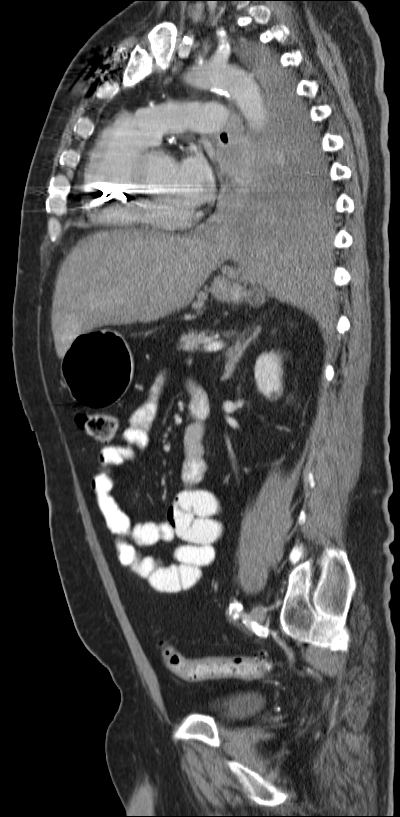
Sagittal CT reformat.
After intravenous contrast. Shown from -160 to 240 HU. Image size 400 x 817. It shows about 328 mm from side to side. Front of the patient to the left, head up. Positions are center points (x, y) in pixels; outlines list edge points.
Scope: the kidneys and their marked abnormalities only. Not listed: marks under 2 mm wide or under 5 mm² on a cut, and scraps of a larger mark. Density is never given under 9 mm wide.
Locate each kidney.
Left kidney tissue: outline (264, 353) (275, 353) (280, 359) (282, 370) (281, 393) (274, 391) (269, 396) (269, 398) (263, 396) (258, 391) (255, 380) (256, 362) (258, 357).
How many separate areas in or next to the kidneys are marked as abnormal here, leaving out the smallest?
One.
The left kidney has a focal lesion of 8 x 8 mm, at center (274, 396).